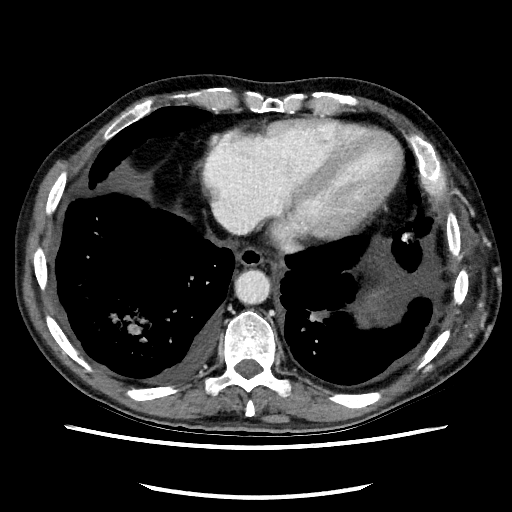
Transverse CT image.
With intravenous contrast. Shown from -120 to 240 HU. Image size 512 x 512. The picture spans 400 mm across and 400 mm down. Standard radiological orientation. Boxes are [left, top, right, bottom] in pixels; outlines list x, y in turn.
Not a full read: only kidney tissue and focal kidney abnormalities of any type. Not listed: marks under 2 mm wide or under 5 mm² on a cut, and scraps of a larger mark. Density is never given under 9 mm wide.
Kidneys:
The slice lies above the level of the kidneys, by about 5 cm; no kidney tissue is cut.